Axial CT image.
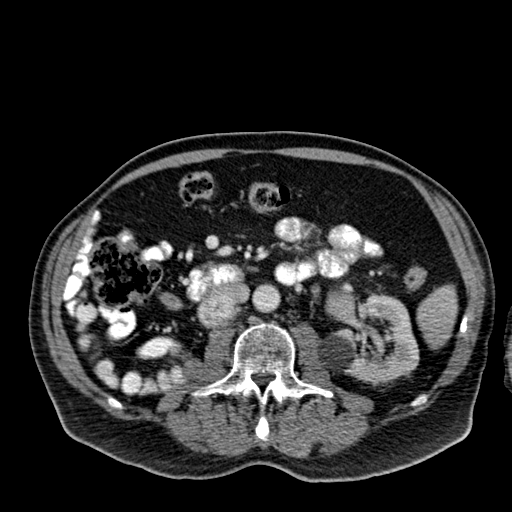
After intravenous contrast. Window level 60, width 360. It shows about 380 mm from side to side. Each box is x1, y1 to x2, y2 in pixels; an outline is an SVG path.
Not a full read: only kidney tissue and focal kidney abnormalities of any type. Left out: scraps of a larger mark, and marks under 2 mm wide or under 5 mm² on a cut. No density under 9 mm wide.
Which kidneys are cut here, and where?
Right kidney tissue: x1=196 y1=292 x2=241 y2=331, as outlined; it is close to the midline and possibly not kidney. Left kidney tissue: outline M372 294H382L385 296L392 297L404 306L409 314L419 351V362L416 368L407 376L397 381L389 383H367L360 381L349 374L344 373L353 361L354 349L352 344L346 337L337 334L341 330H351L354 333L358 339L359 351L366 359L378 361L382 358H387L391 355V349H393V328H391L389 324H387L383 320L374 319L369 314L367 299Z, at the level of its mid portion.
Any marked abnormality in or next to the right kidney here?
No. No focal abnormality is marked in the right kidney on this image.
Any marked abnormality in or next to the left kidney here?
Yes. Focal lesion of the left kidney, medial part, 30 mm, at x1=316 y1=332 x2=355 y2=373; average density -20 HU, darker than the nearby kidney tissue (about 90 HU).